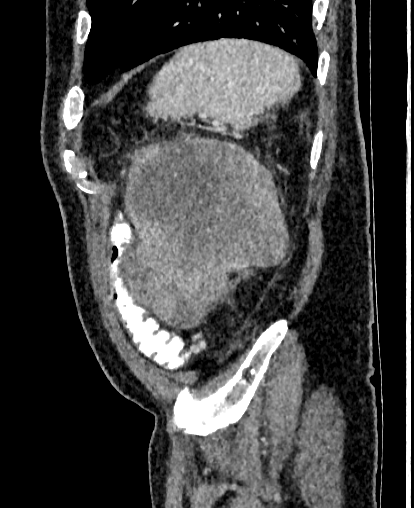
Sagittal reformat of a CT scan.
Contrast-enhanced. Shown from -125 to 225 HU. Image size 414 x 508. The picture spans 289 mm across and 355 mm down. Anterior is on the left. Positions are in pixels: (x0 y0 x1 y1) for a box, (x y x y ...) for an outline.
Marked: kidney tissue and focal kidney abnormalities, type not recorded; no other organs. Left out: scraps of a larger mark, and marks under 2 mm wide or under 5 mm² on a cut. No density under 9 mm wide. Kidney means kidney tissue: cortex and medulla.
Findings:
On the left, this cut meets only the focal lesion; it joins the kidney tissue on other slices.
Focal lesion of the left kidney, 135 x 124 mm, outline (182 138 218 140 233 143 238 147 242 148 253 156 257 161 260 162 267 169 272 177 271 180 274 183 273 189 276 192 278 203 283 211 286 228 289 233 289 250 280 263 266 267 256 267 255 270 250 273 232 272 229 287 213 302 206 313 201 318 200 323 196 327 187 329 177 329 168 325 162 320 158 314 155 314 148 307 138 304 136 302 137 298 129 293 128 277 125 276 119 268 123 262 120 257 128 250 130 246 133 245 139 239 135 235 135 227 125 214 127 195 126 181 128 179 130 157 142 149 152 147 156 142 162 139); attenuation near 55 HU.